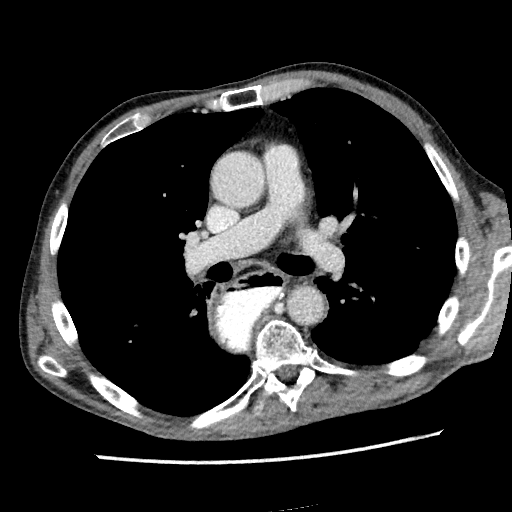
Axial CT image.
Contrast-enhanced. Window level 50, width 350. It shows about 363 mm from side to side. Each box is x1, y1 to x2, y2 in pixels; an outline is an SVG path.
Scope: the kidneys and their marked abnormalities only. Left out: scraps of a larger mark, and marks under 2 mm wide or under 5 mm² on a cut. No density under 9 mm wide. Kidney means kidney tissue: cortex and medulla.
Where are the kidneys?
The slice lies above the level of the kidneys, by about 10 cm; no kidney tissue is cut.
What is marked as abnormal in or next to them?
None.